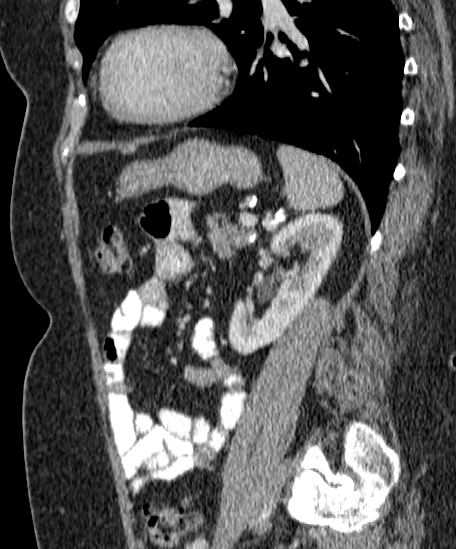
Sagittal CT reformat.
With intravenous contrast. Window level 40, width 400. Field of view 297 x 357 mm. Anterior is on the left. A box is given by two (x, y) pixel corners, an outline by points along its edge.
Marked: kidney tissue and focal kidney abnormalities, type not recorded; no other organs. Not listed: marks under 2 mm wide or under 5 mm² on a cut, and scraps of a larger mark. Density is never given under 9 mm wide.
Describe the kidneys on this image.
Left kidney tissue: (226, 210)-(344, 355).
The left kidney shows no marked focal lesion here.